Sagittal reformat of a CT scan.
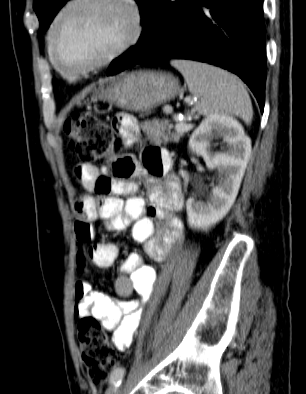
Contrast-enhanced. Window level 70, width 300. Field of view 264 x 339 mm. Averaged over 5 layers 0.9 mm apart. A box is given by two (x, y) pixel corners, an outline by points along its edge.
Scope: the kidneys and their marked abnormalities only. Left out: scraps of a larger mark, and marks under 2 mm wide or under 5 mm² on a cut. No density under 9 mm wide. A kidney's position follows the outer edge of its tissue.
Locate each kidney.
Left kidney tissue: outline (212, 115) (231, 116) (240, 122) (240, 124) (251, 140) (251, 156) (248, 161) (247, 168) (242, 179) (237, 198) (231, 210) (223, 219) (209, 230) (195, 230) (191, 228) (188, 224) (186, 213) (187, 199) (199, 199) (201, 201) (207, 200) (210, 197) (212, 189) (218, 183) (218, 175) (215, 170) (211, 170) (206, 166) (202, 157) (190, 153) (188, 145) (190, 136) (198, 125) (205, 118).
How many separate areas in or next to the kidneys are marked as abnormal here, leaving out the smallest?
None to list on this cut.